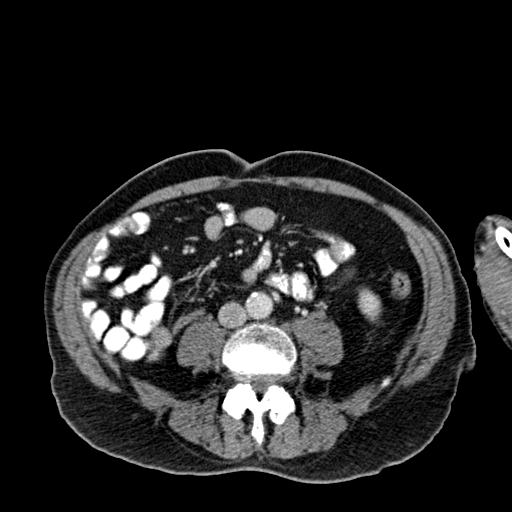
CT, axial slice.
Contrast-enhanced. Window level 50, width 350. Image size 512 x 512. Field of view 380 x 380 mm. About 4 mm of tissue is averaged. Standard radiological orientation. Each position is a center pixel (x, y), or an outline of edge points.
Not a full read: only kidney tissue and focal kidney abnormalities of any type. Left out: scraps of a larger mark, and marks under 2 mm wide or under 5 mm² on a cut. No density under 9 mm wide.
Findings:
The right kidney is not seen on this cut. Left kidney tissue: outline (361, 288) (369, 288) (370, 290) (375, 292) (379, 296) (381, 300) (381, 314) (380, 317) (378, 318) (365, 318) (365, 316) (361, 313) (357, 302) (358, 292) (360, 291), at the level of its lower pole.
No focal abnormality is recorded in the left kidney on this cut.